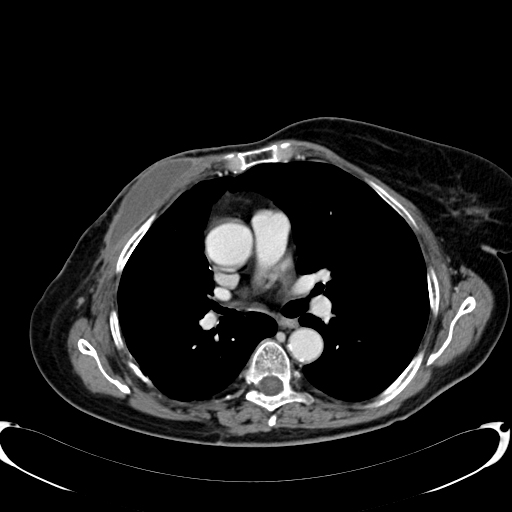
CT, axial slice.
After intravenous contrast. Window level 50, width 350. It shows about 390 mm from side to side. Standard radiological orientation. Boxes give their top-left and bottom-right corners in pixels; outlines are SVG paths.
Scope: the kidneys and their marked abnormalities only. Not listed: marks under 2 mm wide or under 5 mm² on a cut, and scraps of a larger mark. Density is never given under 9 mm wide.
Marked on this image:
No kidney is on this slice, which lies about 15 cm above the level of the kidney.